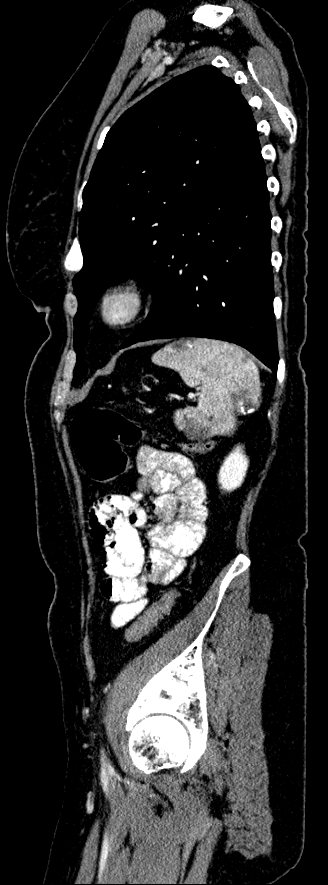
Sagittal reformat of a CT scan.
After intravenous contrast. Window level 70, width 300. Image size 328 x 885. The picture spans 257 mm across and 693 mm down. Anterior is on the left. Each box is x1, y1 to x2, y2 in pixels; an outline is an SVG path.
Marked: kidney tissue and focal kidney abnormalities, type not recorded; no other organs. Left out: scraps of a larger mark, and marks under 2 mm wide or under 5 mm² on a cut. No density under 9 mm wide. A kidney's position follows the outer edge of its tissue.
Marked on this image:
The left renal parenchyma is at x1=216 y1=444 x2=251 y2=493.
No focal abnormality is marked in the left kidney on this image.